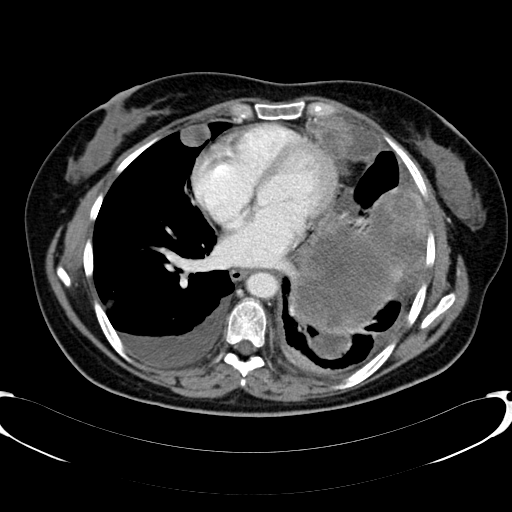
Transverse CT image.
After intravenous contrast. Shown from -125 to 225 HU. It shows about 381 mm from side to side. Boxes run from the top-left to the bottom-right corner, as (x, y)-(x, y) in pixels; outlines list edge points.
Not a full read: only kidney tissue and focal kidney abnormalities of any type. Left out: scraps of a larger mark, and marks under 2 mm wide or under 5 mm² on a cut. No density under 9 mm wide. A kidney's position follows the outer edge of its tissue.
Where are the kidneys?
The slice lies above the level of the kidneys, by roughly 8 cm; no kidney tissue is cut.
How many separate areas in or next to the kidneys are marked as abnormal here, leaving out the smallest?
None.